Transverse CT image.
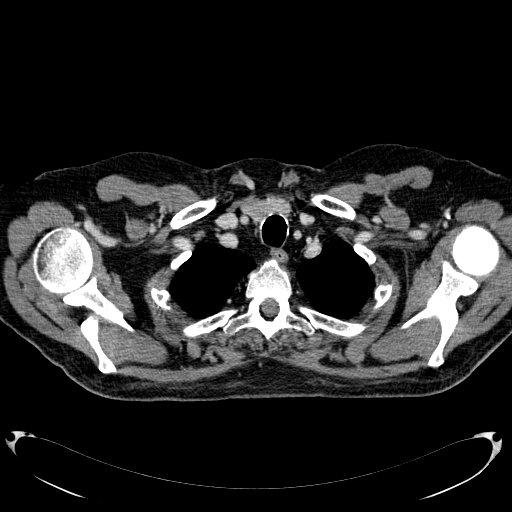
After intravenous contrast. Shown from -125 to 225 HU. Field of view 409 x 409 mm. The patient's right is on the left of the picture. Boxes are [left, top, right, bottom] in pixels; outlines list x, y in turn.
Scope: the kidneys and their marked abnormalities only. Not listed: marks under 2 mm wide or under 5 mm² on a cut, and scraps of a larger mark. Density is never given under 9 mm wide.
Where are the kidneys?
No kidney is on this slice, which lies roughly 23 cm above the level of the kidneys.
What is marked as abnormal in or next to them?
None.